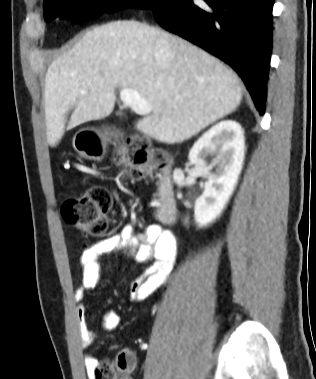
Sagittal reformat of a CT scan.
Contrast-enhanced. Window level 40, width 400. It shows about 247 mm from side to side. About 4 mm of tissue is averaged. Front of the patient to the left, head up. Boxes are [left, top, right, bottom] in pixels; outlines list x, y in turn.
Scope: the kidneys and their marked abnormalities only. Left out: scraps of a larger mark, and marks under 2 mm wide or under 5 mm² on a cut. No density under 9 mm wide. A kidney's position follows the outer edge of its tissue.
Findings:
The right renal parenchyma is at [186, 118, 247, 229].
The right kidney shows no marked focal lesion here.